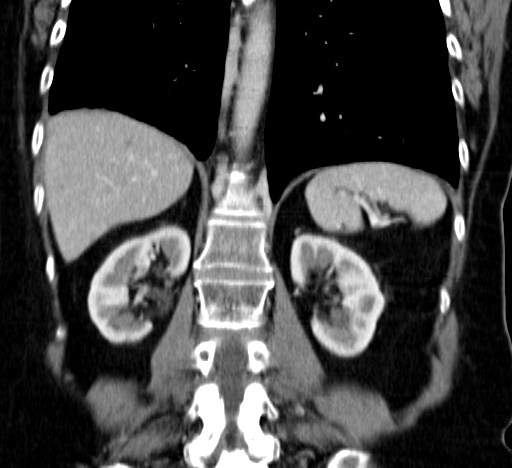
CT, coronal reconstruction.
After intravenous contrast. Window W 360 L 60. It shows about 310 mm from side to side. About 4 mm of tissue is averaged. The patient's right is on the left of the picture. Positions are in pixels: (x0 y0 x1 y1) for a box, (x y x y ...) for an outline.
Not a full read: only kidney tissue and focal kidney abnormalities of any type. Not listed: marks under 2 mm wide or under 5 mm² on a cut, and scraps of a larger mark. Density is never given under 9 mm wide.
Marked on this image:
Right kidney (85 224 193 344). Left kidney (288 231 387 359).
The right kidney shows no marked abnormality here.